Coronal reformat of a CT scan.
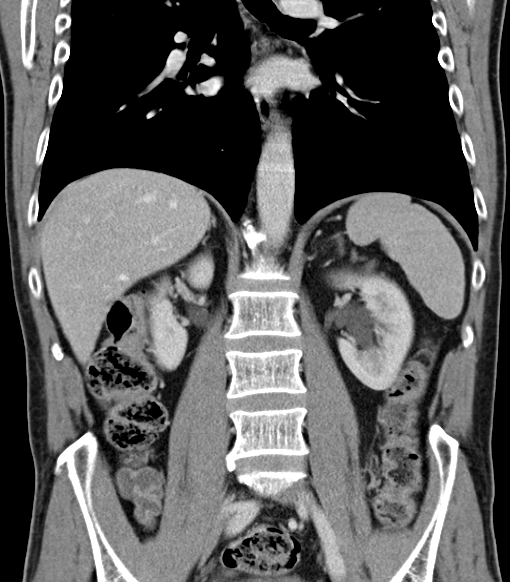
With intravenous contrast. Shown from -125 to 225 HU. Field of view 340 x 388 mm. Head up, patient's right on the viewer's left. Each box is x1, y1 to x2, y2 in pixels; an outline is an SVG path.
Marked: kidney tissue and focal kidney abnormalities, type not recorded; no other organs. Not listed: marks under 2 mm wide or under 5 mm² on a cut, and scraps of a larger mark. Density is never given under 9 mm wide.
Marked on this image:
Right kidney tissue: in two parts, outline M163 279H168L171 285L168 300L172 306L174 315L177 318L178 322L185 326L187 333V343L183 358L177 368L174 370H166L161 368L152 349L153 299L157 291V286Z and outline M199 257H209L213 263V277L209 285L206 288H196L189 281L186 275L187 269L192 262Z. The left renal parenchyma is at x1=330 y1=270 x2=415 y2=393.
No focal abnormality is marked in the right kidney on this image.